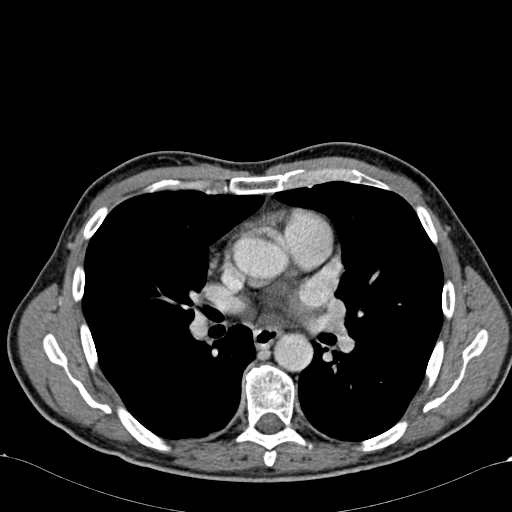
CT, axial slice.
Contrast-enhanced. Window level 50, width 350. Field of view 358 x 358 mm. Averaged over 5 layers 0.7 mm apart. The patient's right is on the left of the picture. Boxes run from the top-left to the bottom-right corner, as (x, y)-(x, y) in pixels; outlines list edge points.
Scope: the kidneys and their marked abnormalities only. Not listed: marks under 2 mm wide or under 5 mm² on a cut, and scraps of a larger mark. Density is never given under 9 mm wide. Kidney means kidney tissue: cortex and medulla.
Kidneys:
No kidney is on this slice, which lies about 14 cm above the level of the kidney.